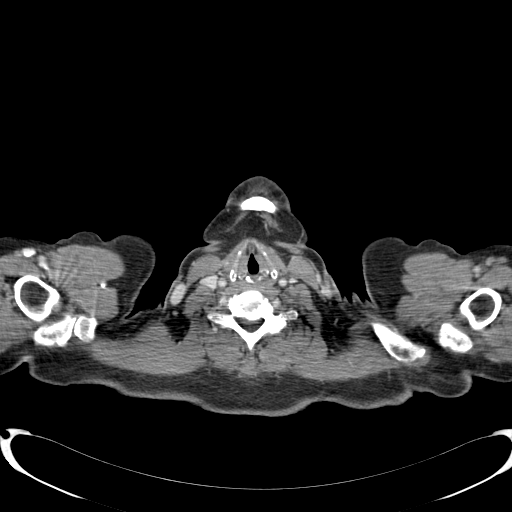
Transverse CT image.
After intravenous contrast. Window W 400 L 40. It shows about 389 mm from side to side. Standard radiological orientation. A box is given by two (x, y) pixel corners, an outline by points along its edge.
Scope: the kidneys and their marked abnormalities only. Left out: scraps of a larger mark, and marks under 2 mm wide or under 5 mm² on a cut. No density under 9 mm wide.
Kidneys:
The slice lies above the level of the kidneys, by about 27 cm; no kidney tissue is cut.